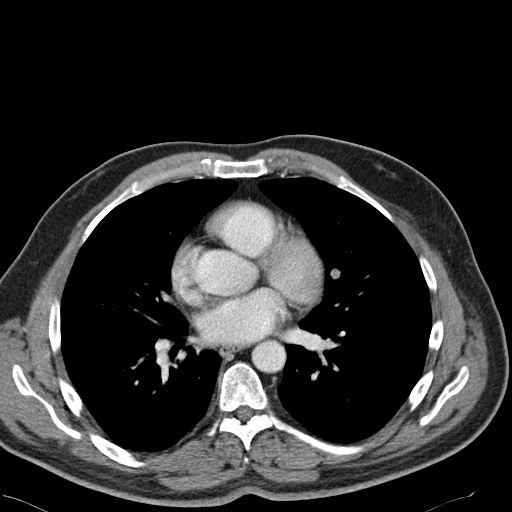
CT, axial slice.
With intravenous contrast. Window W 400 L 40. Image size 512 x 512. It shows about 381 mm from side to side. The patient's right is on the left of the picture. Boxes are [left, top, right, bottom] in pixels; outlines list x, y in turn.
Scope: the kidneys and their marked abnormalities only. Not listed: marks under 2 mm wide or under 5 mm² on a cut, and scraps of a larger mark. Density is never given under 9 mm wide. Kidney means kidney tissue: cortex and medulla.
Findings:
No kidney is on this slice, which lies roughly 12 cm above the level of the kidneys.